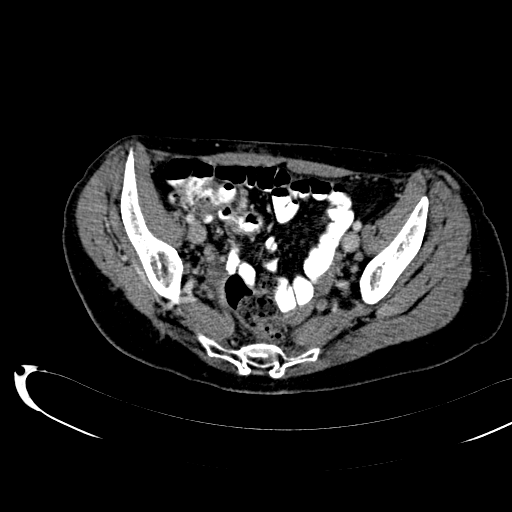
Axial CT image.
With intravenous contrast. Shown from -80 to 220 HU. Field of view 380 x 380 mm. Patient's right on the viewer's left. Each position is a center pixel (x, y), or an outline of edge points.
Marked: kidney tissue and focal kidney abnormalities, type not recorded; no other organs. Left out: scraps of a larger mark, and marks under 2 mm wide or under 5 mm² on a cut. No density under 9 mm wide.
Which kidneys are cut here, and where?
The slice lies below the level of the kidneys, by roughly 14 cm; no kidney tissue is cut.
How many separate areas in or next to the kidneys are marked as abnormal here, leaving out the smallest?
None.